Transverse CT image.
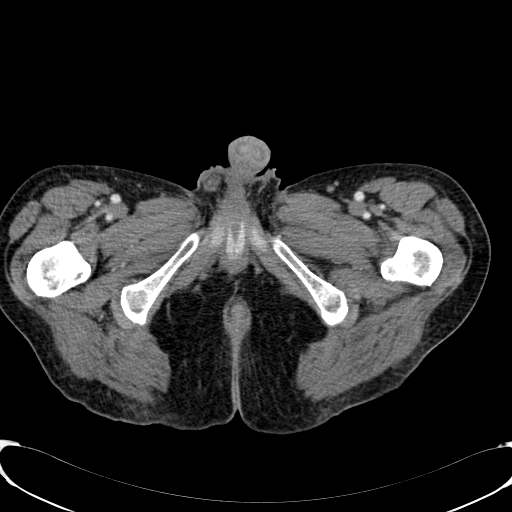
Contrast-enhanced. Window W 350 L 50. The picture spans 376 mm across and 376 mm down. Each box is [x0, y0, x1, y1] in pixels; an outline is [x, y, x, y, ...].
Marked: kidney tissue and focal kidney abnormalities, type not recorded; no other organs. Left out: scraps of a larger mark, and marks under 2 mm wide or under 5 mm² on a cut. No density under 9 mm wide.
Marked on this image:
The slice lies below the level of the kidneys, by roughly 22 cm; no kidney tissue is cut.